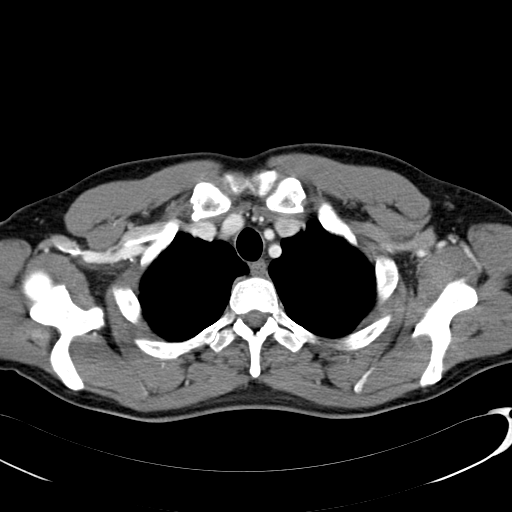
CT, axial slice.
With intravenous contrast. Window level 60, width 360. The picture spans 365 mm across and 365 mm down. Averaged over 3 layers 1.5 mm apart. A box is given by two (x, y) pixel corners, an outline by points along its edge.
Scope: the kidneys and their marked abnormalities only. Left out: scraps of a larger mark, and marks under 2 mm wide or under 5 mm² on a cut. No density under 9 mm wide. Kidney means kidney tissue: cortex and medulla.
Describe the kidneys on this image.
This slice is about 25 cm above the level of the kidneys and shows no kidney.